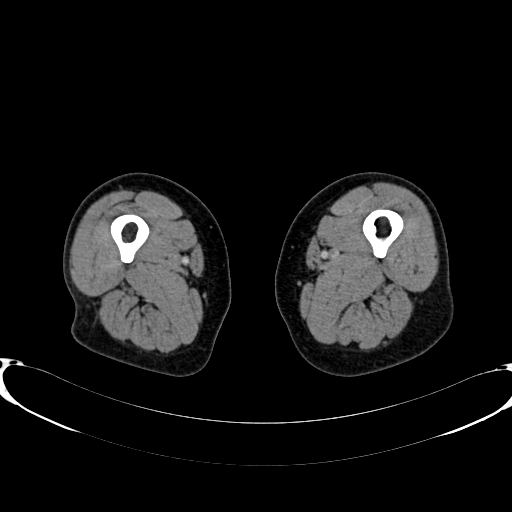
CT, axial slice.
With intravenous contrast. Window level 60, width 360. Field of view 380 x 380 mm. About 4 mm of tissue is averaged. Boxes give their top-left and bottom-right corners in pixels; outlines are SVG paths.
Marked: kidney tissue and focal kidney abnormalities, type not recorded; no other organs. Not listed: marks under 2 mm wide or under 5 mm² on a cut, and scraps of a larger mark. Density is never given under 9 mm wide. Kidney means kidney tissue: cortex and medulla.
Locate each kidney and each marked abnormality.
This slice is roughly 36 cm below the level of the kidneys and shows no kidney.